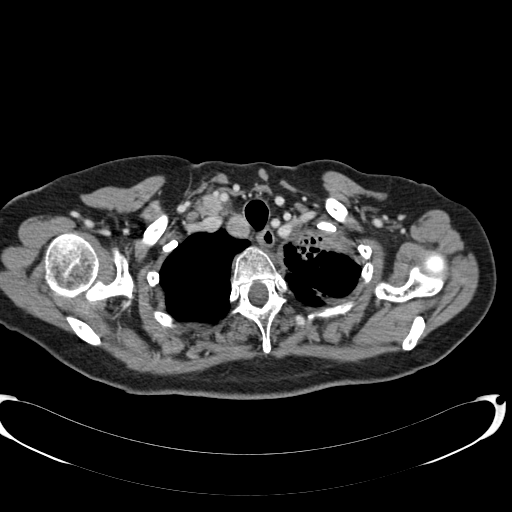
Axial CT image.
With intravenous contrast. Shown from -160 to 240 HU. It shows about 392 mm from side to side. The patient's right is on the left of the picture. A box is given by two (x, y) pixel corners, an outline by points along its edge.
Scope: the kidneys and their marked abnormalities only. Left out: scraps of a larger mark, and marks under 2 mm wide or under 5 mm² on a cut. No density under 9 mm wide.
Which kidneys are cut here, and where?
No kidney is on this slice, which lies roughly 24 cm above the level of the kidneys.
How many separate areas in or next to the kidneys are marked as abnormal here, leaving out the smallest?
None.